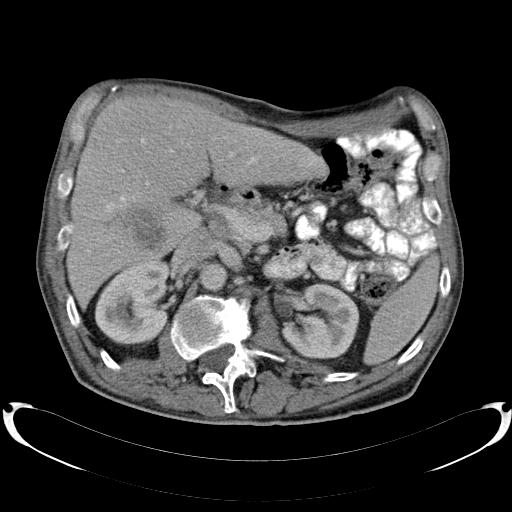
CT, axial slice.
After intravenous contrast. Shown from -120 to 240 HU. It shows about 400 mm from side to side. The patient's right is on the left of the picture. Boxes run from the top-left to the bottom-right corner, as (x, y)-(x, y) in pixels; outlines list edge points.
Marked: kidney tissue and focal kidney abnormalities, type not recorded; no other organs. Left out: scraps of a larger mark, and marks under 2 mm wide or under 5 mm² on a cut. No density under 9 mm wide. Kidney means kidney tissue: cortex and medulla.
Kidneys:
Right kidney tissue: (93, 258)-(171, 346), at the level of its interpolar region. Left kidney (281, 282)-(361, 360), cut through its interpolar region.
No focal abnormality is marked in either kidney on this image.